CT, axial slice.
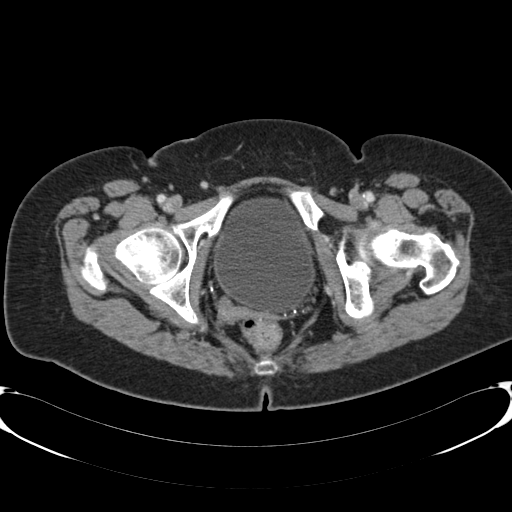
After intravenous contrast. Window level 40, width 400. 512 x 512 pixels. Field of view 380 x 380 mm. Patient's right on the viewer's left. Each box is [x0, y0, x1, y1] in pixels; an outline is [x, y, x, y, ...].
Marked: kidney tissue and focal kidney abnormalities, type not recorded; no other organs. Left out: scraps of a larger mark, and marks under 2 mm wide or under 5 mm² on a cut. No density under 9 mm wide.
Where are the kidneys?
The slice lies below the level of the kidney, by about 16 cm; no kidney tissue is cut.
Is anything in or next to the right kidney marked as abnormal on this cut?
No.
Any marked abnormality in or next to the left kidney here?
No.